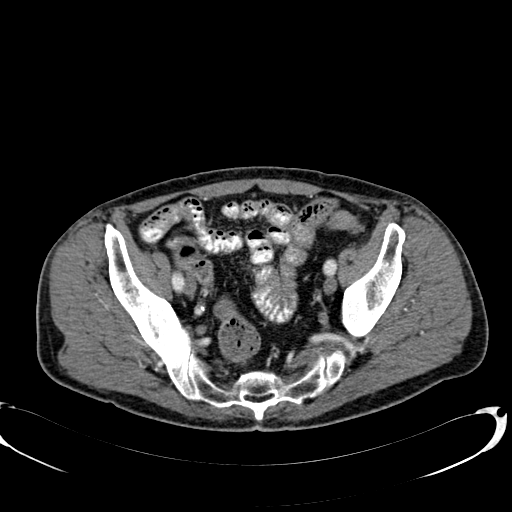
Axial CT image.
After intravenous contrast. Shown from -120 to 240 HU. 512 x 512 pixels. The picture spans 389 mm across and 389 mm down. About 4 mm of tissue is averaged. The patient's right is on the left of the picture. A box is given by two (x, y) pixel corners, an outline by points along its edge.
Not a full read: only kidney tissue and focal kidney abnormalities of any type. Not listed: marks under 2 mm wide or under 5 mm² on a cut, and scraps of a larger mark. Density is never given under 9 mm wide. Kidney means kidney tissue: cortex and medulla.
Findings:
This slice is about 12 cm below the level of the kidney and shows no kidney.